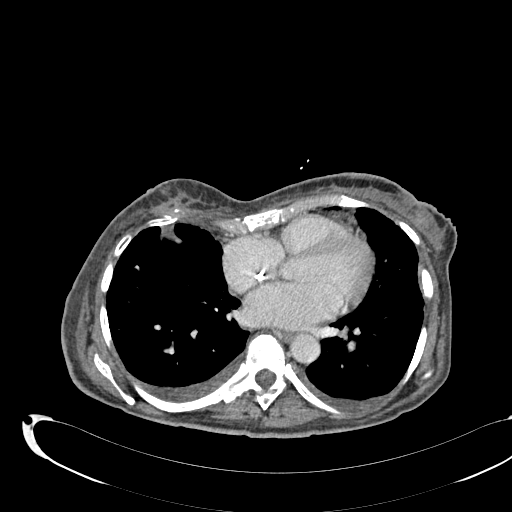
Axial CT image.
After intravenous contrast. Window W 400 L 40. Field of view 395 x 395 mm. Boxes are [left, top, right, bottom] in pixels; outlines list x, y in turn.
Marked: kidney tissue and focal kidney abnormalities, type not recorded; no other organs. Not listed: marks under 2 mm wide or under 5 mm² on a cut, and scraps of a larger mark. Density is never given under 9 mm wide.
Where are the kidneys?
This slice is about 8 cm above the level of the kidneys and shows no kidney.
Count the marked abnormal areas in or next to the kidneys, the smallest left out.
None.